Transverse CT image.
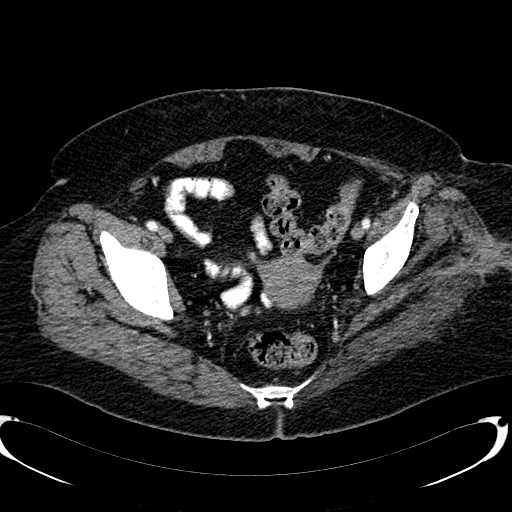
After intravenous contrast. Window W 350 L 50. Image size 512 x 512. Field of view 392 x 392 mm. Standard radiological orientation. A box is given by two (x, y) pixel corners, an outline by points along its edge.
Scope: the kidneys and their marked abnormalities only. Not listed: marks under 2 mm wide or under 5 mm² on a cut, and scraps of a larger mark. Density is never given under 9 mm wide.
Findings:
No kidney is on this slice, which lies about 15 cm below the level of the kidneys.